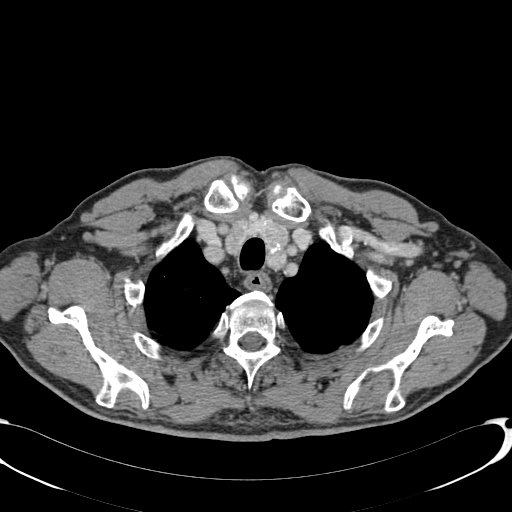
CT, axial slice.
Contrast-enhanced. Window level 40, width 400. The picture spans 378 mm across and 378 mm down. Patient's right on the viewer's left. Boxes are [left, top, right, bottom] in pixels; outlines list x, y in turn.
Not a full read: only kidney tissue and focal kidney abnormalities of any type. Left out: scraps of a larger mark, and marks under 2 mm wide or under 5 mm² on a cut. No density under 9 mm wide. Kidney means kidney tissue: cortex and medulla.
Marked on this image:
This slice is about 28 cm above the level of the kidneys and shows no kidney.